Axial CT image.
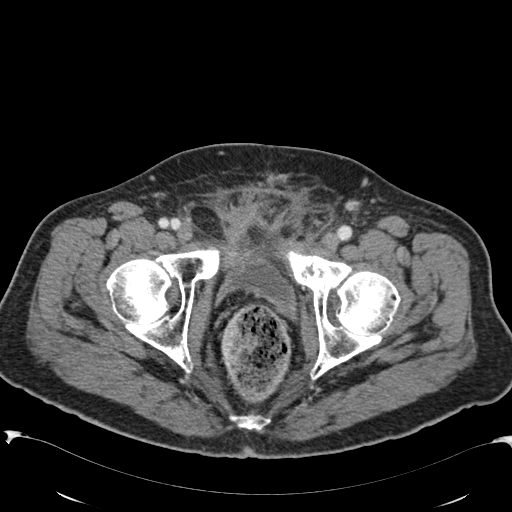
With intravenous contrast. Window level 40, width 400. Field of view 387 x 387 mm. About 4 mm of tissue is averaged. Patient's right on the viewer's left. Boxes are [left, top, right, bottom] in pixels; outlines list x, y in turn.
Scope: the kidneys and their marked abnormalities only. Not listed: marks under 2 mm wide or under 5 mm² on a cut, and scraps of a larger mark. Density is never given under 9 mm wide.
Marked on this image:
No kidney is on this slice, which lies roughly 18 cm below the level of the kidneys.